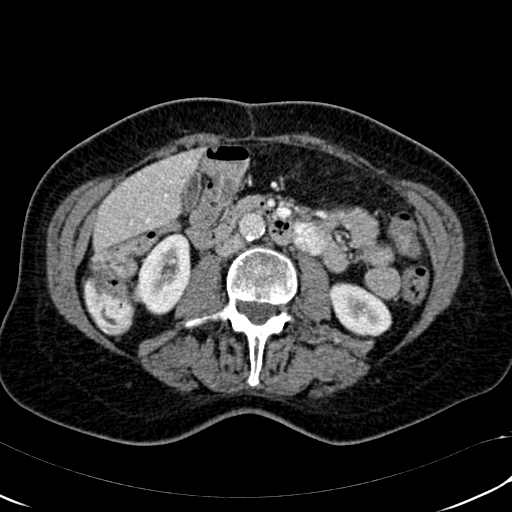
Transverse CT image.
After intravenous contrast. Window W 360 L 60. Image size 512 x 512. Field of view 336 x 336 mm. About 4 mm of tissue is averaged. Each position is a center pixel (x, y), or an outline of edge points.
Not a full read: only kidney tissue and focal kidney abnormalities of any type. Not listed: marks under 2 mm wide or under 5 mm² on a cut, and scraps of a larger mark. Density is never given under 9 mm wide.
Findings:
Right kidney tissue: outline (176, 234) (180, 234) (185, 237) (190, 245) (190, 278) (184, 293) (174, 307) (168, 313) (153, 314) (142, 303) (137, 302) (135, 300) (135, 289) (138, 281) (139, 271) (145, 259) (151, 251) (163, 240) (169, 236). Left kidney tissue: outline (338, 283) (355, 285) (381, 300) (390, 309) (391, 312) (391, 324) (389, 328) (385, 332) (376, 336) (369, 334) (355, 334) (345, 328) (337, 317) (330, 300) (331, 289); the slice crosses its lower third.
No abnormality is recorded in either kidney on this cut.